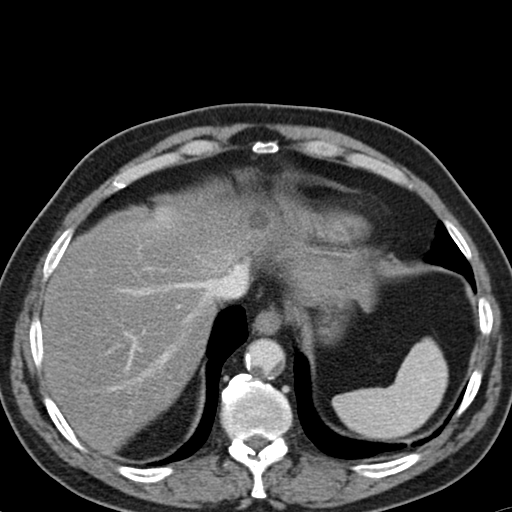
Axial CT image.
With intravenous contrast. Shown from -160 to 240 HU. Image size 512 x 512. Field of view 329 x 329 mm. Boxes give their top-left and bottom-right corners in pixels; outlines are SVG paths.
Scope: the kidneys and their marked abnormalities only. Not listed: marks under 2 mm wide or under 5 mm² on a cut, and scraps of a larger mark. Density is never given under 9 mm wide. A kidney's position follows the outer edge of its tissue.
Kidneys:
The slice lies above the level of the kidneys, by about 3 cm; no kidney tissue is cut.